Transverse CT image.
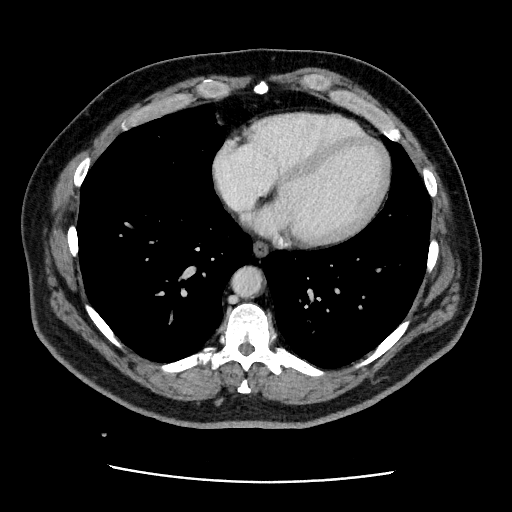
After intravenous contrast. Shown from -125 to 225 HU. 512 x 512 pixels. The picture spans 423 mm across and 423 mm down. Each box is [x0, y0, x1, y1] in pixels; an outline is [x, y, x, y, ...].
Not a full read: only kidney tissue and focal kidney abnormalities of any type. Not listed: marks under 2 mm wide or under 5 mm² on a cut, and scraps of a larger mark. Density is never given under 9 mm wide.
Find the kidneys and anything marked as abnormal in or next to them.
The slice lies above the level of the kidneys, by about 8 cm; no kidney tissue is cut.